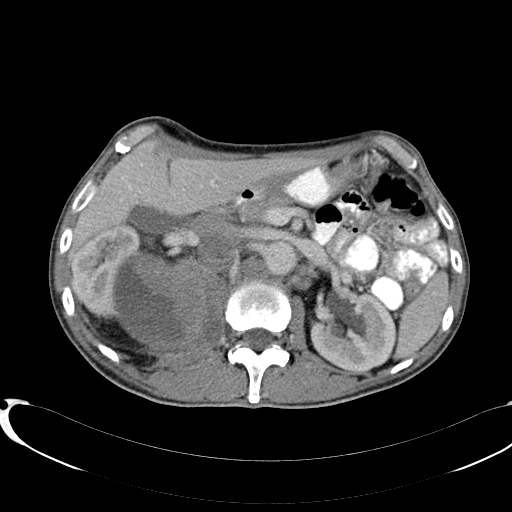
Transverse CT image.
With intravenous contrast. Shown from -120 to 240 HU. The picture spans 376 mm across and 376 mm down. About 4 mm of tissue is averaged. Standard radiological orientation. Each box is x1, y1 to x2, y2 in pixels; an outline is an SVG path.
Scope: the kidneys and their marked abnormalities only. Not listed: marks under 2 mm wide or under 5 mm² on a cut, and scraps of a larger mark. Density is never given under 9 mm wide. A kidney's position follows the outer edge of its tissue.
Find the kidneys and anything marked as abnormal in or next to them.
Right kidney tissue: outline M118 225L132 227L138 233L139 249L138 253L135 256H133L131 260L125 265L123 271L118 277L113 297L114 304L112 314L99 316L96 313L91 312L89 307L83 301V299L75 293L72 287V262L80 249L86 244H88L95 236H97L99 233H102L103 231L112 229L113 227Z. Left kidney tissue: outline M362 294H369L377 299L391 316L395 324L394 349L391 356L383 365L368 370L366 372H350L332 364L317 353L311 339V323L312 321H323L327 323L328 326L334 332L343 338L347 337L349 332L362 334L364 332L366 326L355 314V304Z; the slice crosses its mid portion.
No focal abnormality is marked in either kidney on this image.